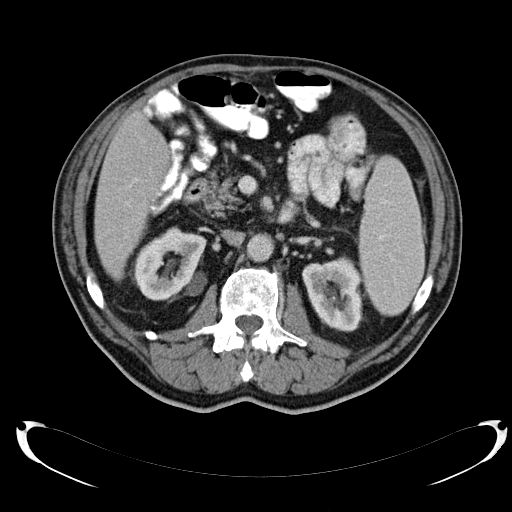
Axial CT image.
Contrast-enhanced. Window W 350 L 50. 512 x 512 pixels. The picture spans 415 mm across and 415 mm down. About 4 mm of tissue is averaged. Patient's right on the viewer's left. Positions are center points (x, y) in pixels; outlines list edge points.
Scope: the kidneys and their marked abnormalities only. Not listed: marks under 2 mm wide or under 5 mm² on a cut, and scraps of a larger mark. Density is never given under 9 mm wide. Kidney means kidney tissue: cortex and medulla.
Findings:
Right kidney tissue: outline (171, 229) (176, 229) (183, 233) (197, 234) (197, 236) (206, 240) (206, 247) (194, 274) (189, 279) (188, 282) (175, 294) (167, 298) (156, 300) (146, 296) (138, 286) (136, 274) (137, 263) (146, 246) (158, 235). Left kidney tissue: outline (342, 258) (350, 260) (359, 274) (358, 290) (361, 300) (361, 320) (358, 327) (354, 331) (348, 332) (329, 327) (321, 320) (320, 317) (317, 315) (315, 309) (313, 308) (310, 298) (308, 297) (305, 281) (303, 280) (302, 276) (302, 271) (307, 265) (328, 263).
Focal abnormality of the right kidney, posteromedial part, 22 x 13 mm, at center (196, 284); mean about 15 HU, close to water in density.
No focal abnormality is recorded in the left kidney on this cut.